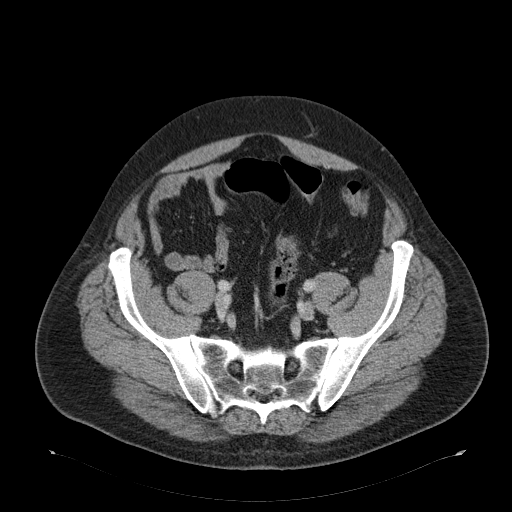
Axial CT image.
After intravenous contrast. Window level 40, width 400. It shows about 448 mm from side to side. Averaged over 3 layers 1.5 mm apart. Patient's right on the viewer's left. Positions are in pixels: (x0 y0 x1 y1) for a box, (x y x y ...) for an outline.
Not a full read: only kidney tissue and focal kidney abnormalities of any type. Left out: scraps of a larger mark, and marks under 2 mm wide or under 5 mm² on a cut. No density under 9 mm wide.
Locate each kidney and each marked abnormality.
No kidney is on this slice, which lies roughly 12 cm below the level of the kidneys.